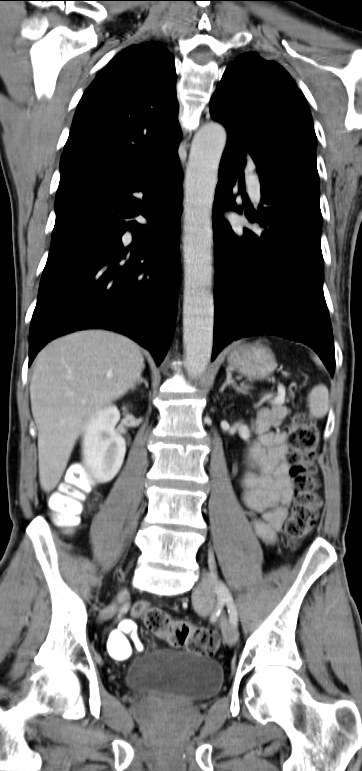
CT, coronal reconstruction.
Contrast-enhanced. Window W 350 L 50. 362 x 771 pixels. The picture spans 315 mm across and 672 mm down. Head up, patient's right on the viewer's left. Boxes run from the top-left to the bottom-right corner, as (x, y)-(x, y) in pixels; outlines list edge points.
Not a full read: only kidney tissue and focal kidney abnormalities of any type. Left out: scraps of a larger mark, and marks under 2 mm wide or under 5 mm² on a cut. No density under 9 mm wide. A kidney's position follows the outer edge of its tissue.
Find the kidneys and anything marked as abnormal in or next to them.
The right renal parenchyma is at (80, 402)-(128, 486). No left kidney on this image.
No focal abnormality is recorded in the right kidney on this cut.